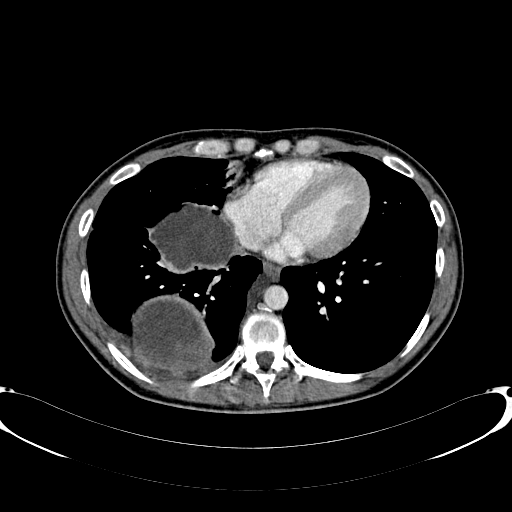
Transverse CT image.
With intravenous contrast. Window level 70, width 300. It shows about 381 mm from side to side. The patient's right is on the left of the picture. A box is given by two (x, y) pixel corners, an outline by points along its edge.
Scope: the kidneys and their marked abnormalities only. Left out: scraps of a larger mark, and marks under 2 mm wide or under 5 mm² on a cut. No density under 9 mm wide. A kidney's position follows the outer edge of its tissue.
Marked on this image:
The slice lies above the level of the kidneys, by roughly 7 cm; no kidney tissue is cut.